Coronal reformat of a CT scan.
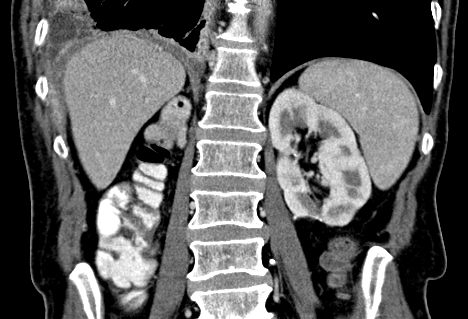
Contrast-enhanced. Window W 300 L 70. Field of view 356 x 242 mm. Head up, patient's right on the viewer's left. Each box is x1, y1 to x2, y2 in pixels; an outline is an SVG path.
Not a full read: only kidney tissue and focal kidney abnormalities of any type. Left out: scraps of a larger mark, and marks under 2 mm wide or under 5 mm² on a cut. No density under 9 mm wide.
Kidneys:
The right renal fossa holds no kidney. Left kidney x1=267 y1=86 x2=374 y2=228.
Left renal focal lesion, at x1=345 y1=205 x2=352 y2=211; only its edge is cut here.